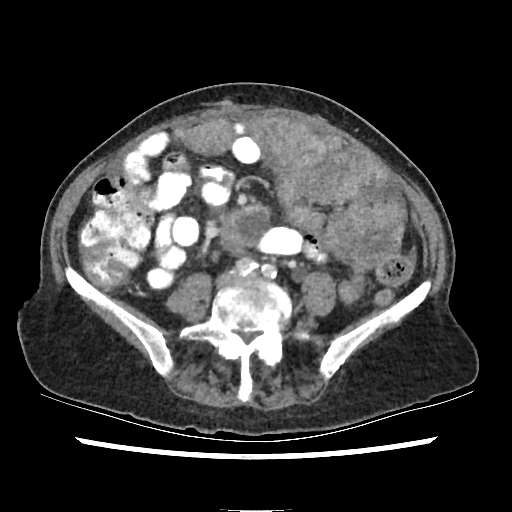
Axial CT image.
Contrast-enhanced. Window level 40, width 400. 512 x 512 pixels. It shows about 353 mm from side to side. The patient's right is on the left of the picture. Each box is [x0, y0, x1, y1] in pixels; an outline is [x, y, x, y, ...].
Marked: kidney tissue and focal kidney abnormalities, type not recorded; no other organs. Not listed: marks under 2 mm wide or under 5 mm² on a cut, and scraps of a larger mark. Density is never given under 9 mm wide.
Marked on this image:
The slice lies below the level of the kidneys, by roughly 3 cm; no kidney tissue is cut.